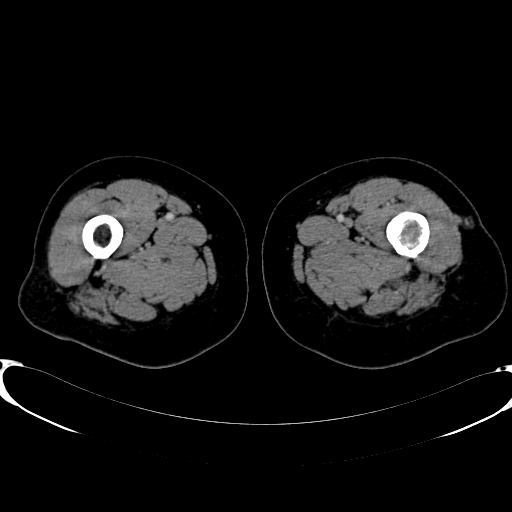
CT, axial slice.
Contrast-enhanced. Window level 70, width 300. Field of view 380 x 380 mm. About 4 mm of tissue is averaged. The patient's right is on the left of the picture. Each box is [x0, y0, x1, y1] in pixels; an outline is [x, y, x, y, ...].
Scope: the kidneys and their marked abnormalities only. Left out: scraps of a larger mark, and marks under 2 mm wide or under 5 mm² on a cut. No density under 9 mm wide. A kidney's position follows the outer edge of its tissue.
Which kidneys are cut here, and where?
No kidney is on this slice, which lies roughly 27 cm below the level of the kidneys.
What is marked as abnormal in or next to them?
None.